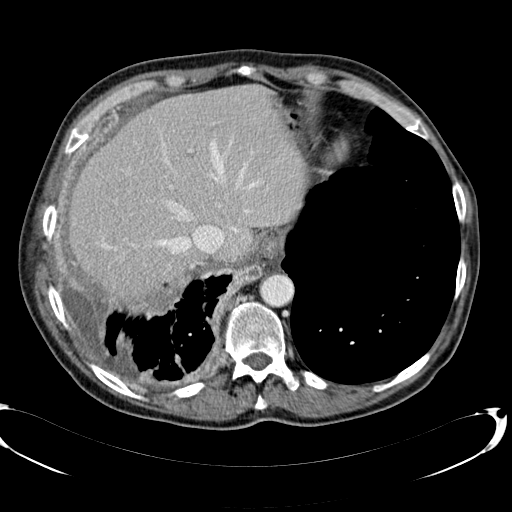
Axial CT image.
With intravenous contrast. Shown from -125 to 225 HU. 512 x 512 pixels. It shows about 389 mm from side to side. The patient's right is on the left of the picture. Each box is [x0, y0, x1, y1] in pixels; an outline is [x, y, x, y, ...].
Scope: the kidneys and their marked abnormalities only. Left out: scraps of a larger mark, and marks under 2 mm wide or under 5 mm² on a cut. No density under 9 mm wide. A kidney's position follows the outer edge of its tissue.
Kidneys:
No kidney is on this slice, which lies roughly 4 cm above the level of the kidney.